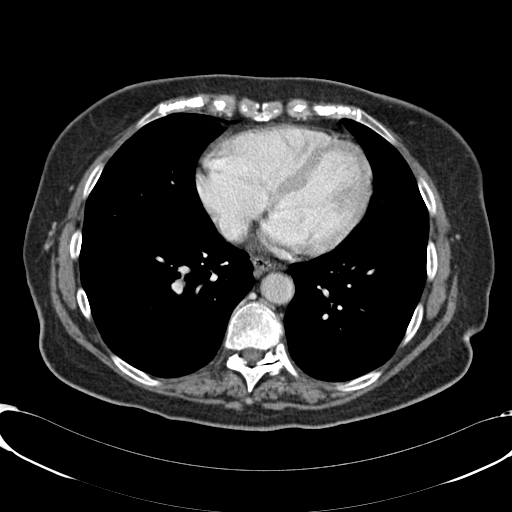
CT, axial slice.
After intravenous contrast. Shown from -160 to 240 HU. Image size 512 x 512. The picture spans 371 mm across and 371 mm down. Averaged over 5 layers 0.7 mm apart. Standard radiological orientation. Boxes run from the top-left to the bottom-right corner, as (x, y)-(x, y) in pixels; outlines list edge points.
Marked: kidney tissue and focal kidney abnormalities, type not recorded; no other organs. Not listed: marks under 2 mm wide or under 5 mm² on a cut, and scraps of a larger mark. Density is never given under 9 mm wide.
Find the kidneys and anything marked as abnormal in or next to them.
No kidney is on this slice, which lies roughly 6 cm above the level of the kidneys.